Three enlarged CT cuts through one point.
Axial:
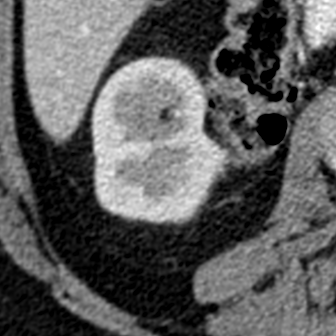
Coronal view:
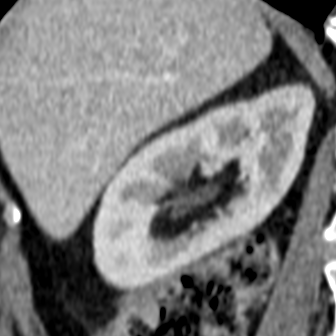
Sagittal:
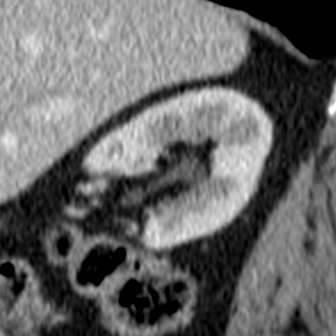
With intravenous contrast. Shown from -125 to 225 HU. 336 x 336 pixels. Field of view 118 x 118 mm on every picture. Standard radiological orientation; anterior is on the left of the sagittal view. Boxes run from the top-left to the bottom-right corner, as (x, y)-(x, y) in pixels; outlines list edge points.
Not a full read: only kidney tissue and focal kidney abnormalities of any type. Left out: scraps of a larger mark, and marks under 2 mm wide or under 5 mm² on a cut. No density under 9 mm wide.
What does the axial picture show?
The right renal parenchyma is at (89, 56)-(230, 226).
No lesion is recorded in the right kidney on this cut.
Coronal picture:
Right kidney tissue: (91, 82)-(316, 293).
No focal abnormality is marked in the right kidney on this image.
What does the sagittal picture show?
Right kidney (84, 84)-(275, 252).
The right kidney shows no marked lesion here.